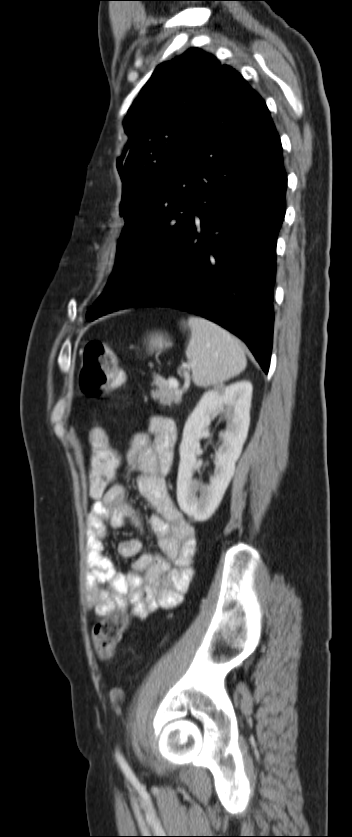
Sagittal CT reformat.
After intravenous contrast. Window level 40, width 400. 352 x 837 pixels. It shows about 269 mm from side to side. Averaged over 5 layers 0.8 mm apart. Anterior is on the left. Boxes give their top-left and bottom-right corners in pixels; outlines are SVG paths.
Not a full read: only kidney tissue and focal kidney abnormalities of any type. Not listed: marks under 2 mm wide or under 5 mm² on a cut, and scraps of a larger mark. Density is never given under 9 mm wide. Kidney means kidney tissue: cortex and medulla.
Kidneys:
Left kidney tissue: outline M246 381L250 382L253 387L250 409L249 431L247 434V439L243 444L242 452L239 456L232 481L229 483L215 513L207 521H194L180 508L177 500V477L179 464L181 460L180 446L186 422L205 392L211 390L218 385L229 386L236 382Z.
The left kidney shows no marked abnormality here.